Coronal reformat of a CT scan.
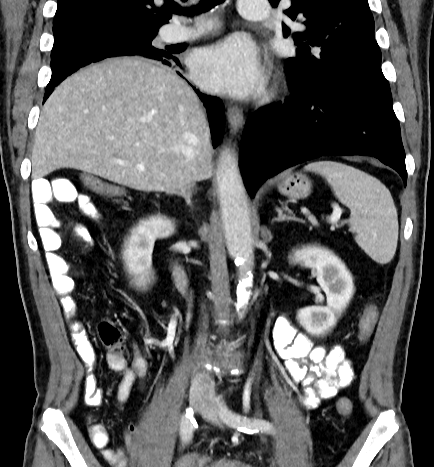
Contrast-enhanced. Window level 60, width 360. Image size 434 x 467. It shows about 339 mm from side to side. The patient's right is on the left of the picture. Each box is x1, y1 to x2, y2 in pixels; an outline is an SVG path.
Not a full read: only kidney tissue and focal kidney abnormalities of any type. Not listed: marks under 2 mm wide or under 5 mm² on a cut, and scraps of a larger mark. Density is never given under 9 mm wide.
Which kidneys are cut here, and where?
Right kidney tissue: x1=121 y1=213 x2=178 y2=289. The left renal parenchyma is at x1=288 y1=243 x2=357 y2=338.
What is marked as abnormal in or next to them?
No focal lesion is recorded in either kidney on this cut.